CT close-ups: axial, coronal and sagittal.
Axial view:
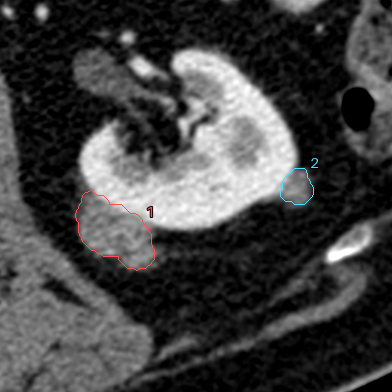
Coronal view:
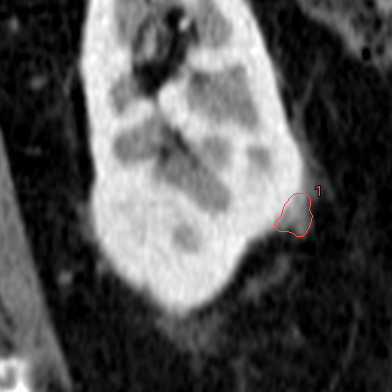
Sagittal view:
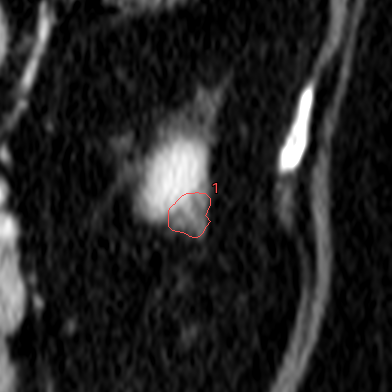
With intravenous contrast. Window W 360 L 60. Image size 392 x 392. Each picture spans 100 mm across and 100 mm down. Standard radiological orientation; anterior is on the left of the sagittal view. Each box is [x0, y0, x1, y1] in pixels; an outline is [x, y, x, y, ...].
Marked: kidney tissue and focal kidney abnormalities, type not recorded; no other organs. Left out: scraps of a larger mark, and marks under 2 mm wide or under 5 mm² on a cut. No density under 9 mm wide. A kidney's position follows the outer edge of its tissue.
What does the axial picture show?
Left kidney tissue: outline [185, 48, 204, 48, 207, 51, 216, 51, 272, 98, 278, 112, 284, 116, 293, 137, 297, 150, 297, 165, 285, 180, 284, 187, 280, 191, 256, 203, 250, 209, 211, 227, 195, 231, 164, 231, 142, 224, 137, 216, 130, 215, 121, 206, 112, 206, 103, 197, 93, 194, 80, 172, 80, 152, 84, 143, 109, 122, 117, 131, 120, 140, 126, 143, 126, 146, 134, 154, 144, 155, 145, 162, 154, 170, 158, 169, 167, 158, 170, 160, 172, 155, 185, 151, 193, 140, 193, 131, 200, 124, 206, 124, 214, 119, 205, 98, 172, 71, 172, 58].
1. 24 by 14 mm focal lesion of the left kidney, posteromedial part, about 60 HU inside, hypodense to the adjacent parenchyma (180 HU).
2. The left kidney has a focal lesion of 9 by 8 mm, lateral part.
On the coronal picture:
Left kidney tissue: outline [88, 0, 247, 0, 256, 15, 260, 33, 272, 56, 291, 134, 302, 152, 305, 168, 304, 182, 286, 205, 283, 213, 250, 243, 229, 283, 210, 299, 183, 312, 173, 312, 162, 307, 151, 296, 142, 293, 116, 269, 101, 251, 98, 232, 90, 216, 93, 205, 94, 169, 81, 66] (partly outside the picture).
1. Focal lesion of the left kidney, lateral part, 11 by 9 mm.
Marked but not outlined on the picture:
Focal lesion of the left kidney, at [82, 219, 100, 244]; only its edge is cut here.
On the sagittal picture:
Left kidney [135, 138, 212, 222].
1. Focal lesion of the left kidney, 12 by 10 mm.
Axial [280, 168, 314, 205], coronal [274, 193, 313, 237] and sagittal [168, 192, 211, 238] show the same focal lesion: left kidney, lateral part, at the junction of the lower third and middle third, 9 mm wide, 10 mm deep and 11 mm tall on these cuts.